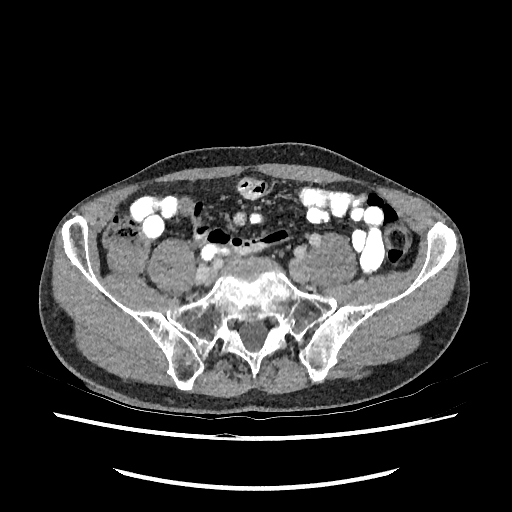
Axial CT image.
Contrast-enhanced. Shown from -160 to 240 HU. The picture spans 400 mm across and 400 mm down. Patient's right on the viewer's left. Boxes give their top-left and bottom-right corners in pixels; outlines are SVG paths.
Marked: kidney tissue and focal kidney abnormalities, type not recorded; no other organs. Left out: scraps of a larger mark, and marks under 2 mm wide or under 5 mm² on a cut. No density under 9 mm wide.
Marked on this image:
The slice lies below the level of the kidneys, by roughly 8 cm; no kidney tissue is cut.